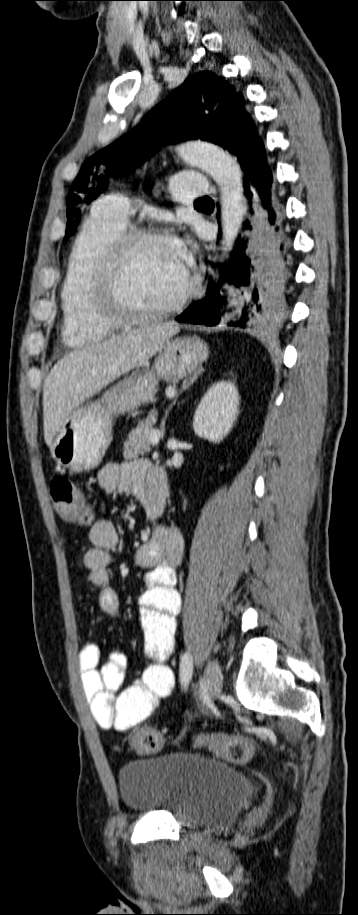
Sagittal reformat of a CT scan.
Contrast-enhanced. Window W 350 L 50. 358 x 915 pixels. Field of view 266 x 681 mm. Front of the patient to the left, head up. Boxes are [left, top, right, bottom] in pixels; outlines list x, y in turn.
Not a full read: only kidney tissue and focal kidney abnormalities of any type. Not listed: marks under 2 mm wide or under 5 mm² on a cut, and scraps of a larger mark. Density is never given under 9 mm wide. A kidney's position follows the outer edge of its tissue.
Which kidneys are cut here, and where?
Left kidney tissue: [191, 379, 241, 443].
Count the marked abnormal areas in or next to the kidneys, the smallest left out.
None.
No lesion is recorded in the left kidney on this cut.